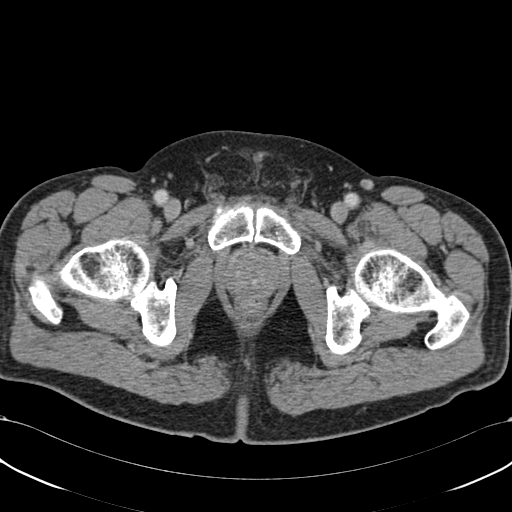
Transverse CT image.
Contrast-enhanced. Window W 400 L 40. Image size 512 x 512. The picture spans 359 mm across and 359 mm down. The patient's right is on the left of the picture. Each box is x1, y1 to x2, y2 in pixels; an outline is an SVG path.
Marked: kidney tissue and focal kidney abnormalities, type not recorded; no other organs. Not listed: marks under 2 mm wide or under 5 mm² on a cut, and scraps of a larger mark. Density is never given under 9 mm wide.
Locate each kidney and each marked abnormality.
The slice lies below the level of the kidneys, by about 18 cm; no kidney tissue is cut.